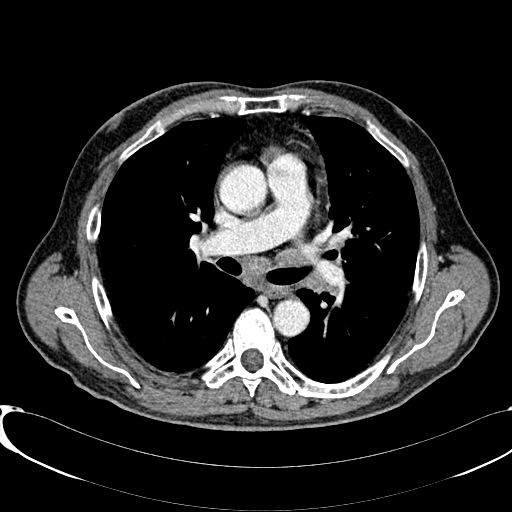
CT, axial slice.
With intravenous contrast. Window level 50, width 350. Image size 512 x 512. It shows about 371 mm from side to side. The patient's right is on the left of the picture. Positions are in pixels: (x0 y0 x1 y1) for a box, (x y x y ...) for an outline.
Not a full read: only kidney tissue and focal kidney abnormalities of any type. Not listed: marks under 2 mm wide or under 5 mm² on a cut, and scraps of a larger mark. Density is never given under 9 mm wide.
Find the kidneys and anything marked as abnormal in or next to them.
This slice is roughly 14 cm above the level of the kidneys and shows no kidney.